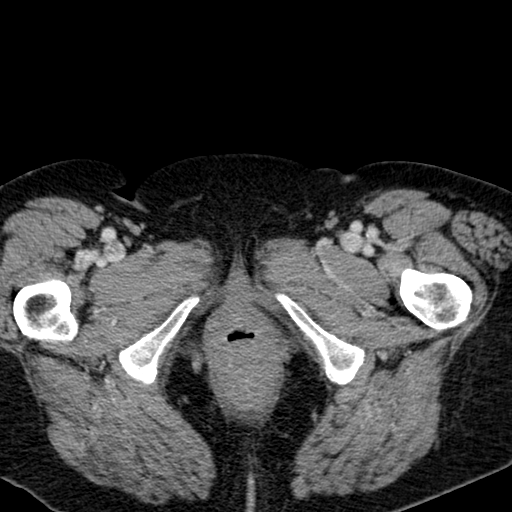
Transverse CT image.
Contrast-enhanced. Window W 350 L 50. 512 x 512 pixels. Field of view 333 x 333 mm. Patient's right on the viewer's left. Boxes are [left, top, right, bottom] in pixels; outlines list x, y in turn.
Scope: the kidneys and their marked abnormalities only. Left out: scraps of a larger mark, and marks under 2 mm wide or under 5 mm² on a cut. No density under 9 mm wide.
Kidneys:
No kidney is on this slice, which lies roughly 21 cm below the level of the kidneys.